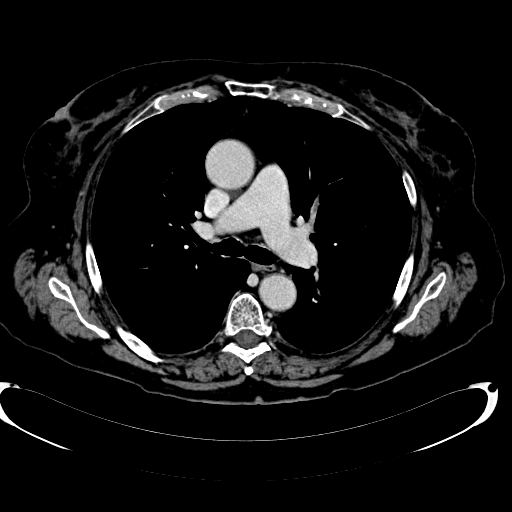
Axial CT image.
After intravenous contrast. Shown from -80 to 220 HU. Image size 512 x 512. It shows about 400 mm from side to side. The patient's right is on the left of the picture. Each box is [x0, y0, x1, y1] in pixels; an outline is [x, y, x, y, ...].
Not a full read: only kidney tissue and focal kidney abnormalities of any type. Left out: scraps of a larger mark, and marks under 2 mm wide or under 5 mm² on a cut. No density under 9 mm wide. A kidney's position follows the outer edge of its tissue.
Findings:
The slice lies above the level of the kidneys, by about 18 cm; no kidney tissue is cut.